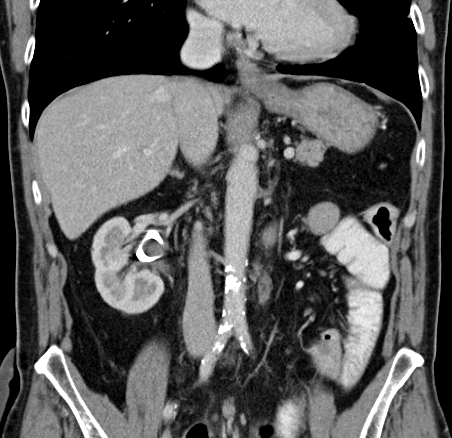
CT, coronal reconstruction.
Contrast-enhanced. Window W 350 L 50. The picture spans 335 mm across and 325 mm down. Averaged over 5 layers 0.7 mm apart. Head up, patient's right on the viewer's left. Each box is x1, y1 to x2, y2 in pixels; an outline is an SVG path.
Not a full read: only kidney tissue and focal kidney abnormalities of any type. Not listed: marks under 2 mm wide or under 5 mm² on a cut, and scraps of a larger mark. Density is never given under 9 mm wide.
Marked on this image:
Right kidney tissue: x1=90 y1=214 x2=166 y2=316. There is no left kidney.
Focal lesion of the right kidney, at x1=89 y1=247 x2=96 y2=253; under 5 mm on this cut. Focal lesion of the right kidney, at x1=104 y1=260 x2=110 y2=266; only its edge is cut here.